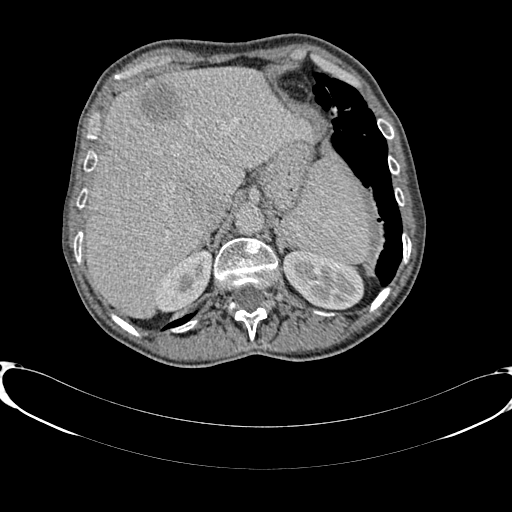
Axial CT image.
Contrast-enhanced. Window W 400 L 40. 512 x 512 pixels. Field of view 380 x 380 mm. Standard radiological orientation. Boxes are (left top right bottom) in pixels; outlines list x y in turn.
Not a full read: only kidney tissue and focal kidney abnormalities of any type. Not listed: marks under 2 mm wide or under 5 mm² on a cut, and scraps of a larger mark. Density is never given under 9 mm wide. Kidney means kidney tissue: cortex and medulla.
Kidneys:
Right kidney tissue: outline (202 251 209 252 212 256 211 276 206 285 205 290 190 306 184 307 181 310 167 311 160 309 156 305 155 300 156 288 158 287 159 280 175 265 181 263 183 260 188 259 195 253), cut through its upper pole. Left kidney tissue: outline (295 251 309 254 317 254 337 260 350 266 363 281 364 290 362 296 350 308 345 310 322 309 314 306 294 288 284 272 283 262 285 257 289 253), at the level of its upper pole.
No lesion is recorded in either kidney on this cut.